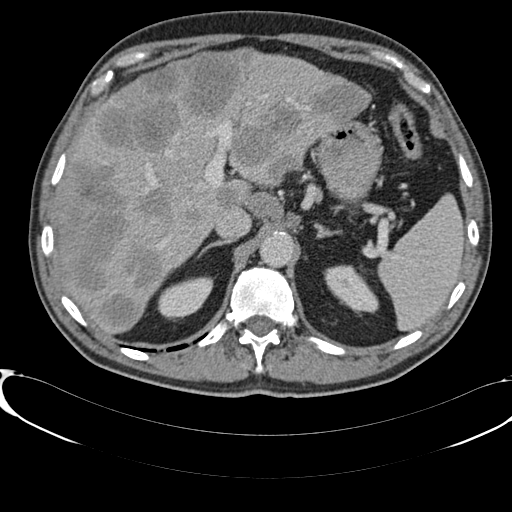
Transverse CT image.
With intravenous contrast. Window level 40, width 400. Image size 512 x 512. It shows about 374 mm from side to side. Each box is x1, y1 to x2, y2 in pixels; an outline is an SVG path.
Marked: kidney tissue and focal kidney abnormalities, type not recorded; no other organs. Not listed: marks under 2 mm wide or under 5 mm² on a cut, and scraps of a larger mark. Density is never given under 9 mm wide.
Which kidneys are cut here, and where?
Right kidney tissue: outline M200 278H207L211 281V292L205 299L204 303L200 306V308H198L196 311L190 314H187L184 317H166L162 310L160 309V300L162 299L163 294L171 287L181 285L185 282L195 281L196 279Z, at the level of its upper pole. Left kidney tissue: outline M334 267L353 268V270L363 279V281L366 283L370 291L374 294L376 300L375 311H355L354 309L348 307L343 301L331 292L329 286L327 285L326 272L330 268Z, cut through its upper pole.
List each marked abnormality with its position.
No focal lesion is recorded in either kidney on this cut.